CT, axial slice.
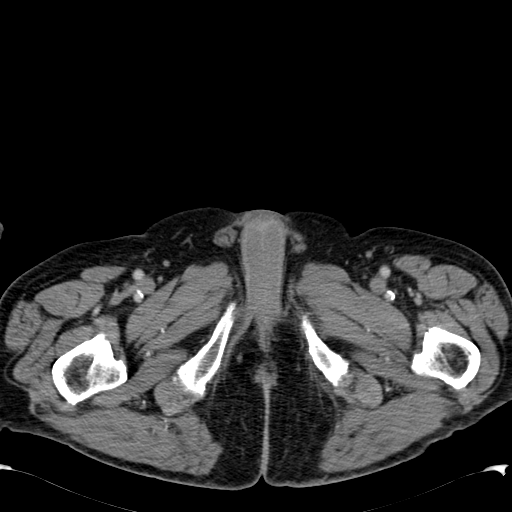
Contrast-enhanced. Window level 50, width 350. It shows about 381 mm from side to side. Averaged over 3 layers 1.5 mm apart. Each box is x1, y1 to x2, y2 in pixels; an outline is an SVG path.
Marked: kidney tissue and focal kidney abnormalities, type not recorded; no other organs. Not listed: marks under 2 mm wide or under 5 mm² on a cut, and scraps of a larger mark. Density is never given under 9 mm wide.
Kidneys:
No kidney is on this slice, which lies about 26 cm below the level of the kidneys.